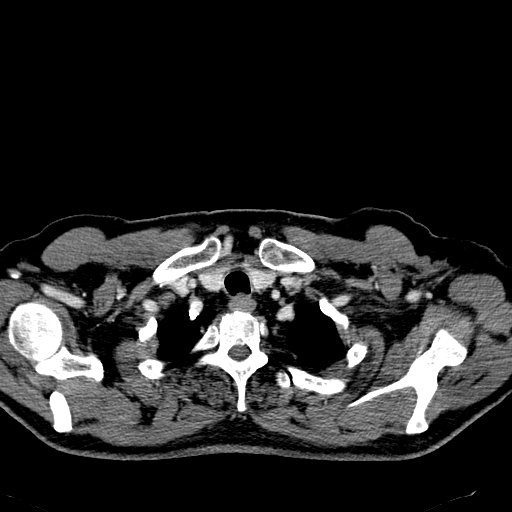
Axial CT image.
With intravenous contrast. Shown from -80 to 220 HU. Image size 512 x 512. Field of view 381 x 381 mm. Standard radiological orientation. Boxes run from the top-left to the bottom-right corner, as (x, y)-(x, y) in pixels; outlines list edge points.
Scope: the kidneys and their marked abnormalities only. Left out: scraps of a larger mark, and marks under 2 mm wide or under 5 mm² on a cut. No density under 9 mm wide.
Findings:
The slice lies above the level of the kidneys, by about 24 cm; no kidney tissue is cut.